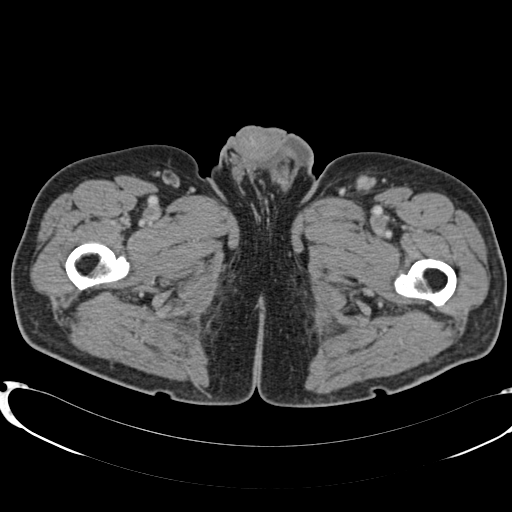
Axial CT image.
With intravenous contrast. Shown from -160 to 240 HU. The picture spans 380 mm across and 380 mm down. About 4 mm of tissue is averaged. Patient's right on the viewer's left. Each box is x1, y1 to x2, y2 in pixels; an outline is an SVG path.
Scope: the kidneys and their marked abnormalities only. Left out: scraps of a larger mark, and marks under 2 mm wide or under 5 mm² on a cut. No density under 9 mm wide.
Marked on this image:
The slice lies below the level of the kidney, by about 23 cm; no kidney tissue is cut.